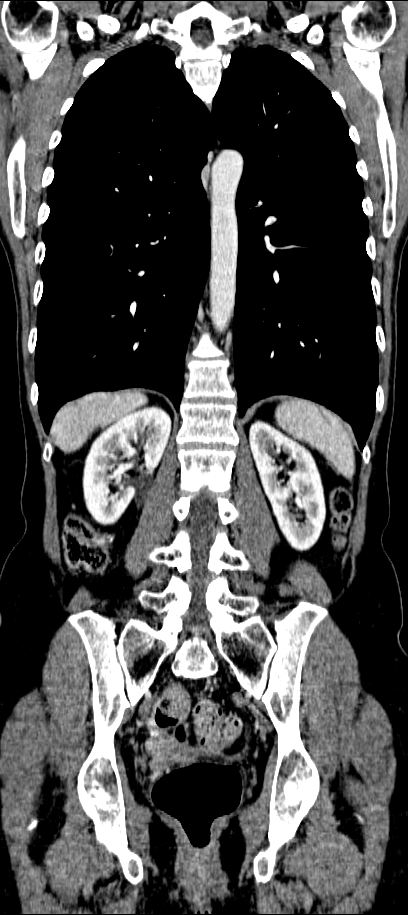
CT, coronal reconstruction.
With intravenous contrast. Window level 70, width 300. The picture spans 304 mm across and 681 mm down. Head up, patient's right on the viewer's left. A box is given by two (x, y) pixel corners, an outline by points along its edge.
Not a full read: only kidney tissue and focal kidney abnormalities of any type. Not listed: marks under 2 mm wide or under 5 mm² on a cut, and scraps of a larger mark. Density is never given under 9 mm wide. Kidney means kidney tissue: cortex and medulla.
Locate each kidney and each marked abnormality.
Right kidney (82, 403)-(173, 528). Left kidney (247, 419)-(328, 552).
No lesion is recorded in either kidney on this cut.